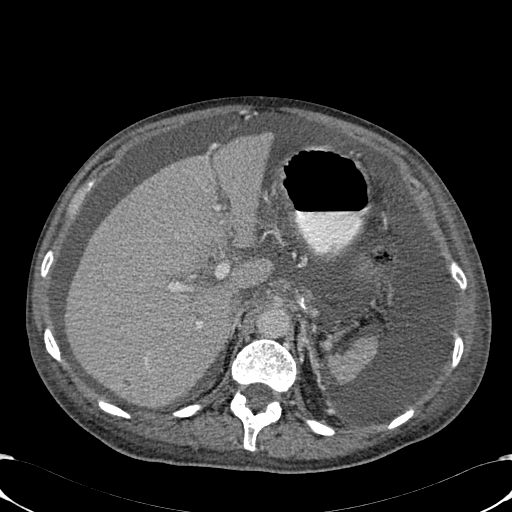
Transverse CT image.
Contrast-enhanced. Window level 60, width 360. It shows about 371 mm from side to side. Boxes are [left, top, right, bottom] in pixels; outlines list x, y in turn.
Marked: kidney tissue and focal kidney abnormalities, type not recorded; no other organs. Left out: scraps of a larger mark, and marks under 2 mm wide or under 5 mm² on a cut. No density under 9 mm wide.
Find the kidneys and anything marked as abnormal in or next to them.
No kidney is on this slice, which lies less than 3 cm above the level of the kidneys.